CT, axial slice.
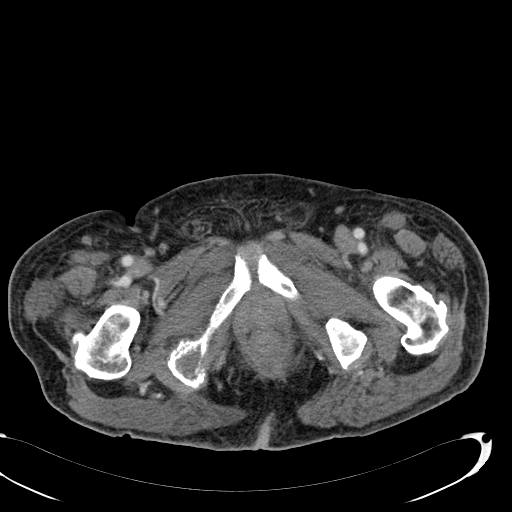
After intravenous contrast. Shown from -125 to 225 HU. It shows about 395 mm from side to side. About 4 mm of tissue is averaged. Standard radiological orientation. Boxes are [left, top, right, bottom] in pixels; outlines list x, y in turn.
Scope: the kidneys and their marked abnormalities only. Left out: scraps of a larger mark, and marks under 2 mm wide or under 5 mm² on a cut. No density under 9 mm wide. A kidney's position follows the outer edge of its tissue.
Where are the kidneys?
The slice lies below the level of the kidneys, by about 16 cm; no kidney tissue is cut.
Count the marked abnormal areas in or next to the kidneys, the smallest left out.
None.